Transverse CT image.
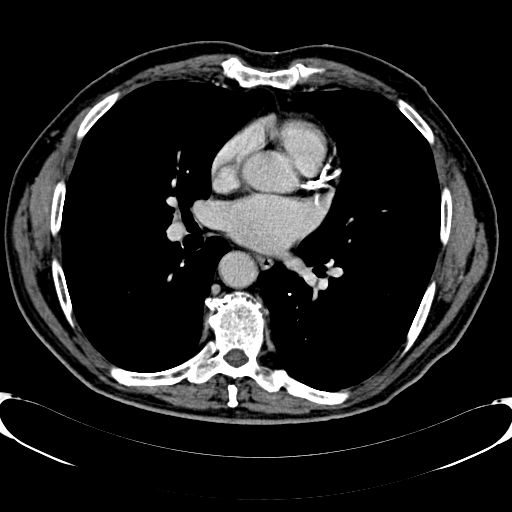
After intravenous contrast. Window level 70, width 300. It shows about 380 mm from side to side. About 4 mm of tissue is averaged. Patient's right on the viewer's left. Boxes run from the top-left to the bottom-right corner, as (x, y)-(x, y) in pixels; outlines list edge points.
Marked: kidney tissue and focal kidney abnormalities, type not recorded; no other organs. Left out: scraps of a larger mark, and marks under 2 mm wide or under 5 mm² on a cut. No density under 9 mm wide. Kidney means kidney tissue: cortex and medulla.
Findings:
No kidney is on this slice, which lies about 12 cm above the level of the kidneys.